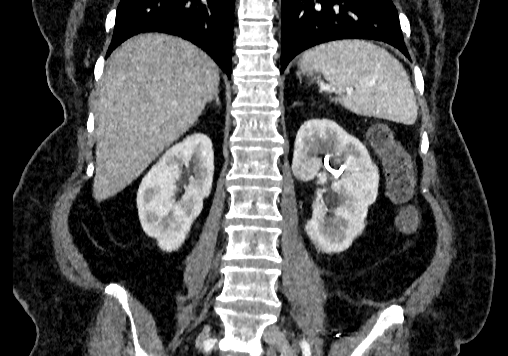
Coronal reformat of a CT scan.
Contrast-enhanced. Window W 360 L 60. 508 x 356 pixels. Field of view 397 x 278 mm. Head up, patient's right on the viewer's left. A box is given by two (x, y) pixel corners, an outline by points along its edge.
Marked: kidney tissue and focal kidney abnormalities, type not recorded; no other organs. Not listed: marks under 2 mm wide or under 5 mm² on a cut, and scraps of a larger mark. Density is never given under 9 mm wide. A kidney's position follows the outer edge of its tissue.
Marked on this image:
Right kidney (135, 131)-(216, 253). Left kidney tissue: (290, 116)-(381, 255).
No focal abnormality is marked in either kidney on this image.